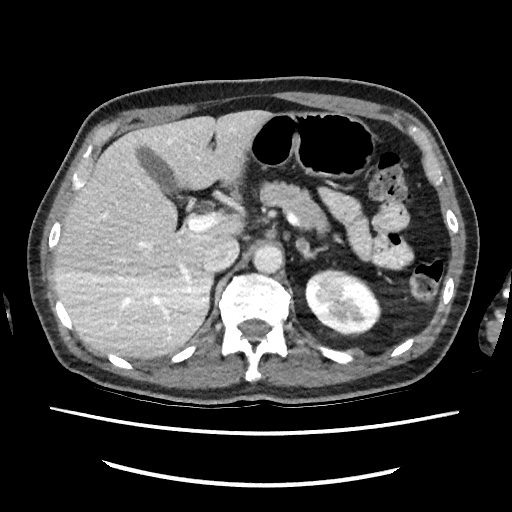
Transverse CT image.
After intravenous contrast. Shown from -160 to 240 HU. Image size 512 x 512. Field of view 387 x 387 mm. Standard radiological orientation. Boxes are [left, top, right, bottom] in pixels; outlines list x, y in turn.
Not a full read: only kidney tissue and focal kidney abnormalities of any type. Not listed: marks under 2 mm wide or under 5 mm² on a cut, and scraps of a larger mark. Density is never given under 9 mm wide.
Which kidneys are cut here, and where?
No right kidney on this image. Left kidney tissue: outline [329, 270, 339, 271, 340, 273, 351, 275, 352, 277, 359, 279, 368, 288, 370, 293, 376, 300, 378, 306, 378, 316, 372, 327, 364, 332, 343, 334, 342, 332, 337, 332, 334, 329, 328, 327, 327, 325, 321, 323, 318, 316, 312, 311, 310, 305, 308, 304, 307, 284, 314, 275]; the slice crosses its upper pole.
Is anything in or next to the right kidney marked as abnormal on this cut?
No.
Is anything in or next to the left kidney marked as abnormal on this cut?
No. No focal abnormality is recorded in the left kidney on this cut.